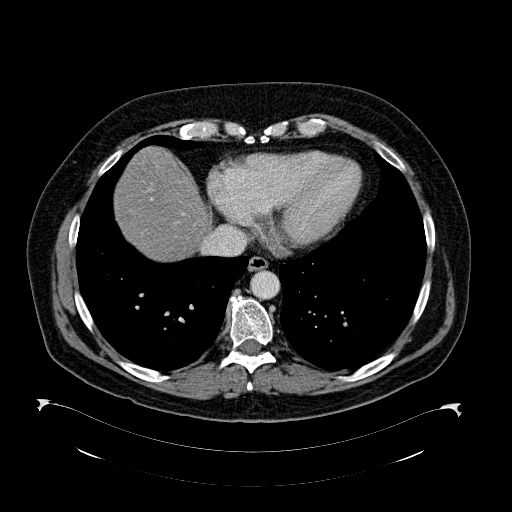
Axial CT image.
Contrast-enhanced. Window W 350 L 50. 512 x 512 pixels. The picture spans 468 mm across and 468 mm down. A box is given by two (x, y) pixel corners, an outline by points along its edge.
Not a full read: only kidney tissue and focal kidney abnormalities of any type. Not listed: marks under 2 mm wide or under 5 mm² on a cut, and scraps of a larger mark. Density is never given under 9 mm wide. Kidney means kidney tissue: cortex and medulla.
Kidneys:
The slice lies above the level of the kidneys, by about 7 cm; no kidney tissue is cut.